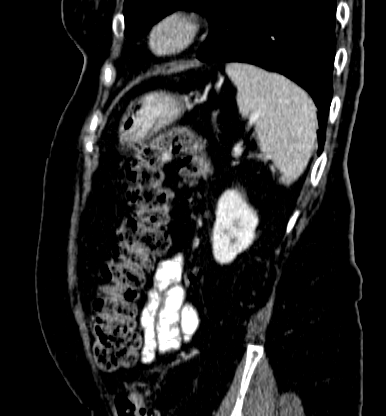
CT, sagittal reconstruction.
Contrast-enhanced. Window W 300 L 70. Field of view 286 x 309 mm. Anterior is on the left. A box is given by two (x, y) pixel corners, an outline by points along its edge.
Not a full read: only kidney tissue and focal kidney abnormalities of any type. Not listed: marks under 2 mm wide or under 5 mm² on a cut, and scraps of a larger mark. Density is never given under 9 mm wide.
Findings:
Left kidney tissue: outline (233, 188) (236, 188) (244, 194) (245, 199) (249, 205) (257, 213) (259, 217) (259, 224) (256, 229) (255, 240) (252, 242) (252, 244) (233, 261) (231, 261) (227, 265) (222, 265) (214, 258) (213, 255) (213, 224) (216, 219) (217, 202) (226, 190) (231, 190).
No abnormality is recorded in the left kidney on this cut.